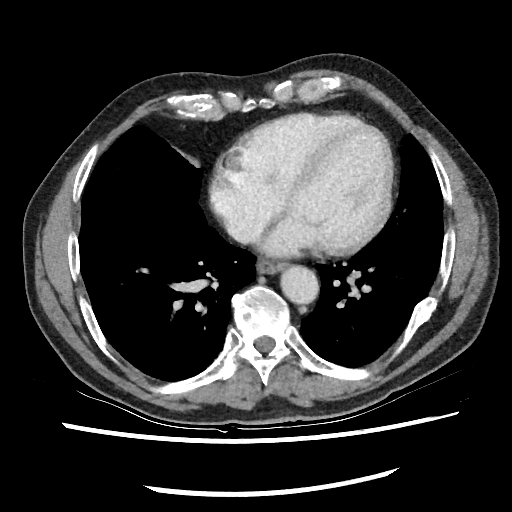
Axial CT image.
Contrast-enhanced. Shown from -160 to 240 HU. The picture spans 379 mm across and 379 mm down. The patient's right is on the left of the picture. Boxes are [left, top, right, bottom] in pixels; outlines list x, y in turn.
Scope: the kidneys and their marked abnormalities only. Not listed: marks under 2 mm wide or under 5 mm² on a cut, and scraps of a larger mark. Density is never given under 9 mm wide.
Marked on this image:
No kidney is on this slice, which lies about 10 cm above the level of the kidneys.